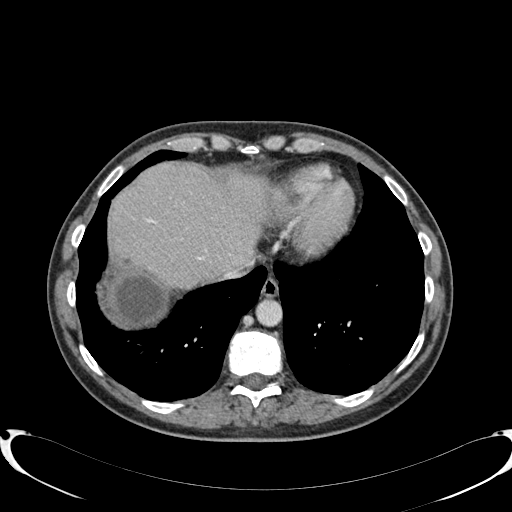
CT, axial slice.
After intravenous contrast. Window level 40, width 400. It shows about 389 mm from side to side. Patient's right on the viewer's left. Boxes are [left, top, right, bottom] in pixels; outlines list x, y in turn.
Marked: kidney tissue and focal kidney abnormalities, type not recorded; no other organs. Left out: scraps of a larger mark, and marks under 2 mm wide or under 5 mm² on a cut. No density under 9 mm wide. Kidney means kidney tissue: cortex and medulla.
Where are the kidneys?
The slice lies above the level of the kidneys, by about 5 cm; no kidney tissue is cut.
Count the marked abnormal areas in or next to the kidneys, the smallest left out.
None.